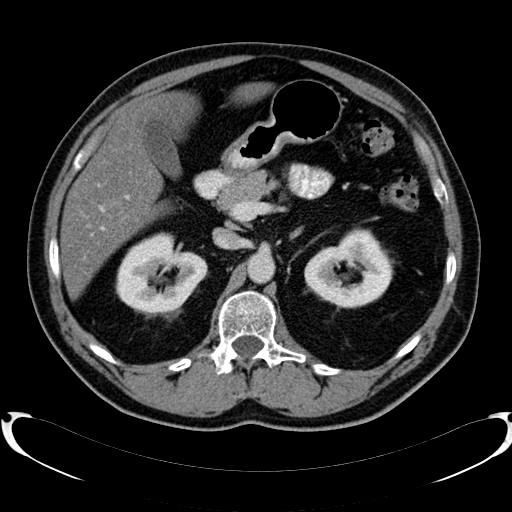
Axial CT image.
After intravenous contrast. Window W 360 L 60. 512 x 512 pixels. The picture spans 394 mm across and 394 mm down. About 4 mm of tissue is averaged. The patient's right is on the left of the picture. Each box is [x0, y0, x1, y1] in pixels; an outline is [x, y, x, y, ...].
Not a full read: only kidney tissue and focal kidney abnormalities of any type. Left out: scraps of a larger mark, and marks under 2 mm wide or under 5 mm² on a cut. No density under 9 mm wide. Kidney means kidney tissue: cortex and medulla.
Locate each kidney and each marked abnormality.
Right kidney [114, 231, 210, 316]. Left kidney [302, 229, 393, 310], at the level of its upper pole.
| Finding | Site and notes | Size | Density | Location |
|---|---|---|---|---|
| focal abnormality, right kidney | only its edge is cut here | - | - | [171, 290, 176, 296] |
No focal abnormality is marked in the left kidney on this image.